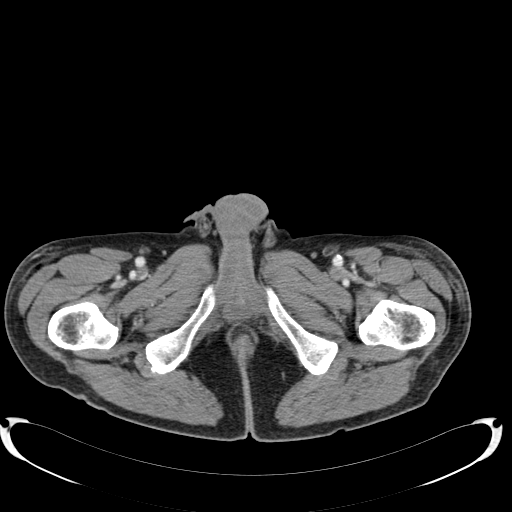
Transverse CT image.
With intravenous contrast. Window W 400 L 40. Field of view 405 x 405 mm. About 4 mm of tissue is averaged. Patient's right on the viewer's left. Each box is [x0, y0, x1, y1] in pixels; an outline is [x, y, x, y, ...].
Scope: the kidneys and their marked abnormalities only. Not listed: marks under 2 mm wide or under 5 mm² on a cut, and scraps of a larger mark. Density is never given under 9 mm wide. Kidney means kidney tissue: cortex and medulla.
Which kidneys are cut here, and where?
The slice lies below the level of the kidney, by roughly 21 cm; no kidney tissue is cut.
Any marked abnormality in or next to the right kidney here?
No.
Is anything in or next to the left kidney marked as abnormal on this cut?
No.